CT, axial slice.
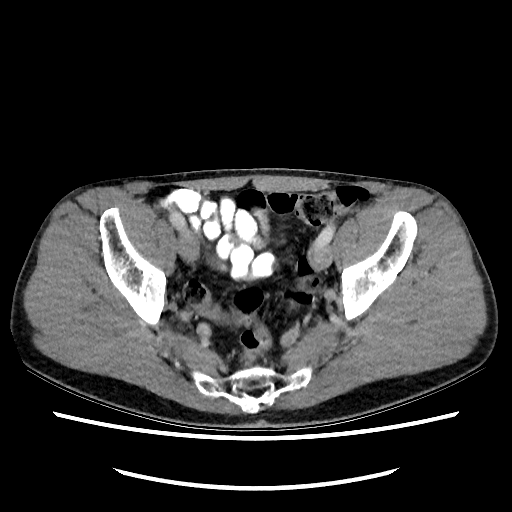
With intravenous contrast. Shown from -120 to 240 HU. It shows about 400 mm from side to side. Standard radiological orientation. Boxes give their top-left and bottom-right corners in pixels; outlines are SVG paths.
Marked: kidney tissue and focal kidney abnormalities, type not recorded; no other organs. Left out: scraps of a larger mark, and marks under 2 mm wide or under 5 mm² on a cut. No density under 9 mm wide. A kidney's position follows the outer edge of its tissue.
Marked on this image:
This slice is roughly 14 cm below the level of the kidneys and shows no kidney.